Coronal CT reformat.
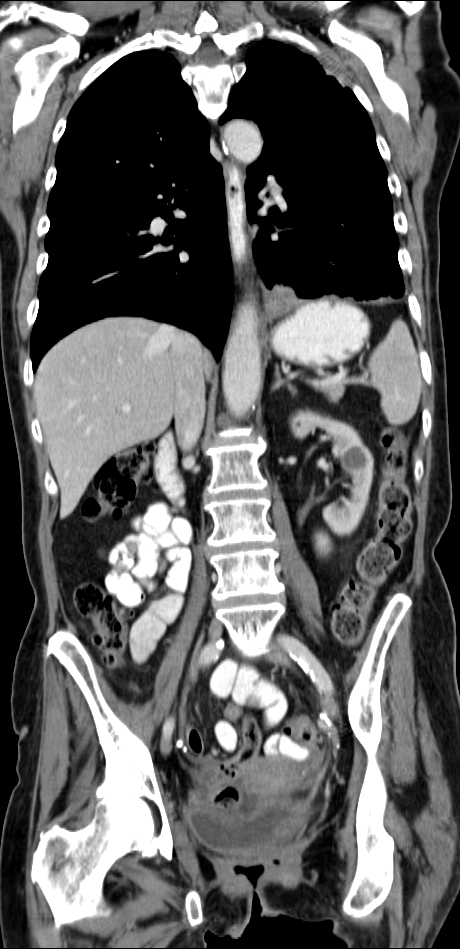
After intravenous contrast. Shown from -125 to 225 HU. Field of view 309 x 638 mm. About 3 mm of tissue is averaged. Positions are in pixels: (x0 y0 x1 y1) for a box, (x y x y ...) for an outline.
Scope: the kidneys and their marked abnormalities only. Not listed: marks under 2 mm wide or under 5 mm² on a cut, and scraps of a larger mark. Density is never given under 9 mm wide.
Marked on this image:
The right kidney is not seen on this cut. Left kidney tissue: outline (299 413 312 413 348 425 356 432 362 443 368 449 372 456 374 463 373 477 367 501 367 506 357 527 350 534 341 536 334 533 324 520 323 512 327 505 333 502 345 500 349 497 351 492 351 479 345 473 345 469 363 467 366 462 365 457 359 449 355 447 347 451 339 458 331 439 326 432 321 429 317 429 314 433 307 436 304 439 297 439 292 433 291 422 292 418).
| Finding | Site and notes | Size | Density | Location |
|---|---|---|---|---|
| abnormality, left kidney | smaller than 5 mm in this plane | - | - | (295 421 302 429) |
| abnormality, left kidney | middle third | 18 mm | about 25 HU inside, darker than the nearby kidney tissue (about 115 HU) | (338 446 367 470) |